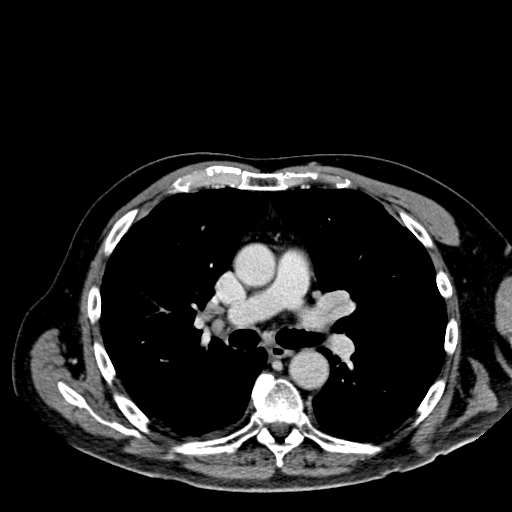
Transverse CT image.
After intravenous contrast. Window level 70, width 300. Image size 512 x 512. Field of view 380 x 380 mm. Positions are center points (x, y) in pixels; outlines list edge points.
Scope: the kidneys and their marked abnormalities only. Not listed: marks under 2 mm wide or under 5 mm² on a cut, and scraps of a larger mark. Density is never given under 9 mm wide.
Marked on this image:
No kidney is on this slice, which lies roughly 16 cm above the level of the kidney.